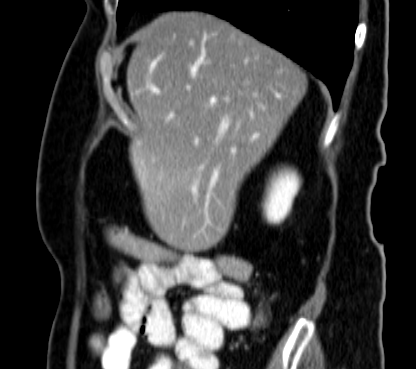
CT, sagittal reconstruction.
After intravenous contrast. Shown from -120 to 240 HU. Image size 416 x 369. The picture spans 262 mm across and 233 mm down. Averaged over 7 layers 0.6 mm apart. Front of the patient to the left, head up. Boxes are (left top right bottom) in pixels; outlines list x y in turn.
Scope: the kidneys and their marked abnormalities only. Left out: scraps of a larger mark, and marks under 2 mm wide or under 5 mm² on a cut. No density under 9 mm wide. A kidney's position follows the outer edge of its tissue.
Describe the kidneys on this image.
Right kidney (265 169 300 223).
No focal abnormality is recorded in the right kidney on this cut.